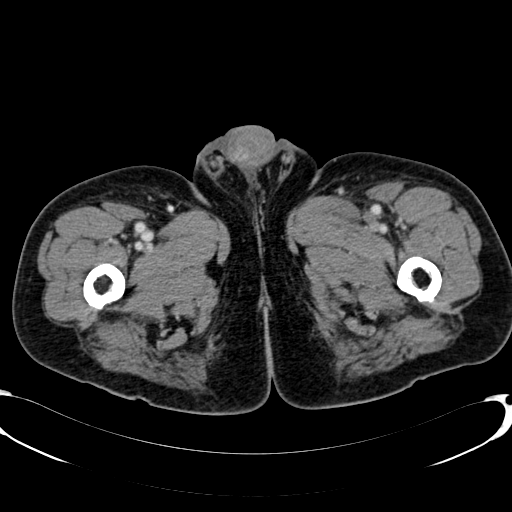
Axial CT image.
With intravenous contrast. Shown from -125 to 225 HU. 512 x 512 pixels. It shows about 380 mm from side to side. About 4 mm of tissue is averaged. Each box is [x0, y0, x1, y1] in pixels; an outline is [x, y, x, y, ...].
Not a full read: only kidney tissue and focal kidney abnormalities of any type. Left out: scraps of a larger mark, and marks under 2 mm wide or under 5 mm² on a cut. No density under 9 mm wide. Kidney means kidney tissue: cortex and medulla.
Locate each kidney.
This slice is roughly 26 cm below the level of the kidneys and shows no kidney.
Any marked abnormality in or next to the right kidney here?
No.
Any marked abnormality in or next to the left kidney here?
No.